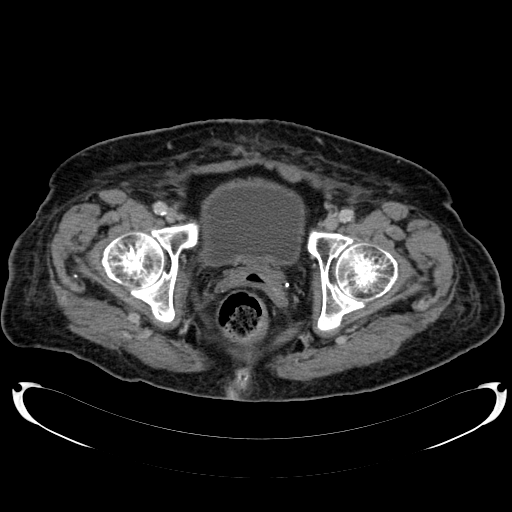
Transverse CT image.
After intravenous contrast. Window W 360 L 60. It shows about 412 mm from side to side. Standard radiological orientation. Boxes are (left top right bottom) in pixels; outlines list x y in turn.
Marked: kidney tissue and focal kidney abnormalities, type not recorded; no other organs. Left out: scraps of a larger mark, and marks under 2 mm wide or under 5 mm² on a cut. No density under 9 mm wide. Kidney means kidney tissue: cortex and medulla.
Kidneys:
No kidney is on this slice, which lies roughly 16 cm below the level of the kidneys.